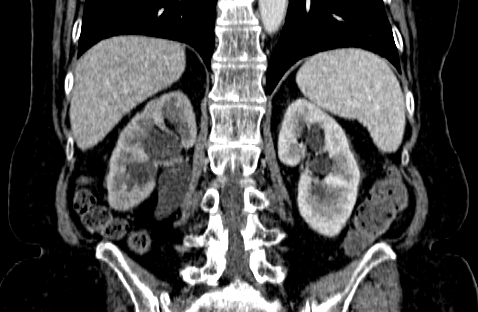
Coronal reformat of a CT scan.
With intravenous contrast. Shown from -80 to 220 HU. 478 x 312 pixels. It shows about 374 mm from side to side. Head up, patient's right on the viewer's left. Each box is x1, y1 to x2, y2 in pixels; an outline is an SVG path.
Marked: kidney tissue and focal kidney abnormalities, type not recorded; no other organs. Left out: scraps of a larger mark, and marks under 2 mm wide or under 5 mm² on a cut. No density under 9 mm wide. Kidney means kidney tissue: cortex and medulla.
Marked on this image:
The right renal parenchyma is at x1=104 y1=88 x2=199 y2=213. The left renal parenchyma is at x1=275 y1=96 x2=363 y2=239.
No focal abnormality is marked in either kidney on this image.